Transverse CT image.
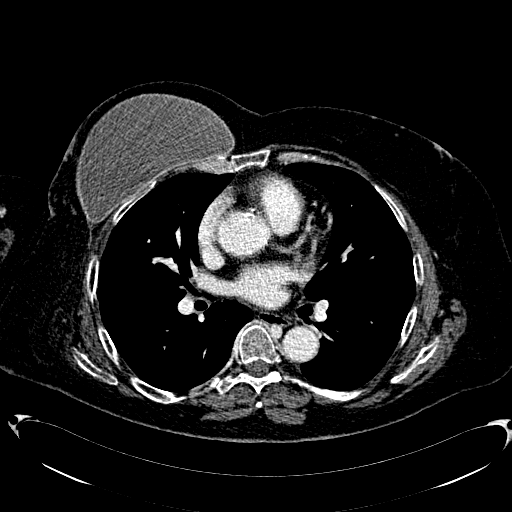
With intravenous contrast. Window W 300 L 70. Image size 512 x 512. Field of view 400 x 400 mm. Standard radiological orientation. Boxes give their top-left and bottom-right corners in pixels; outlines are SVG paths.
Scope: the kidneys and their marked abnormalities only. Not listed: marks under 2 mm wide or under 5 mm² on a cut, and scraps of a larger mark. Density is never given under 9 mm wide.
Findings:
The slice lies above the level of the kidneys, by roughly 13 cm; no kidney tissue is cut.